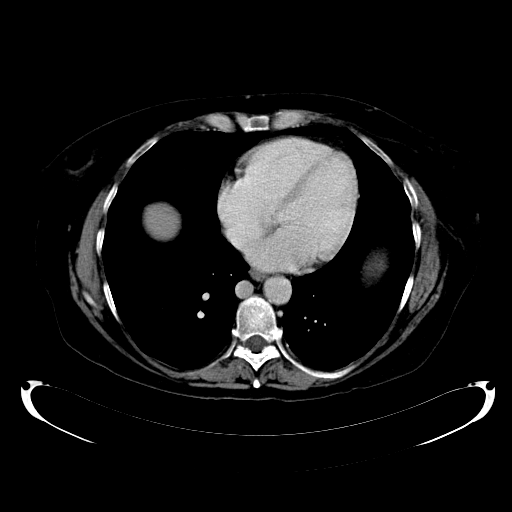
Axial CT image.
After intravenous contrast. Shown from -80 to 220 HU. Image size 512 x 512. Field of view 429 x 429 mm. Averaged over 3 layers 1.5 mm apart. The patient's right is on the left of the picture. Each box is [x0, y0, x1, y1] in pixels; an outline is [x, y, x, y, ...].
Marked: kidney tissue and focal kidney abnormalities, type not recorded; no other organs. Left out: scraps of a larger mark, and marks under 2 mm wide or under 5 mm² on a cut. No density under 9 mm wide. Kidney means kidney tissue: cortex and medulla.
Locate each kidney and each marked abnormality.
This slice is roughly 8 cm above the level of the kidney and shows no kidney.